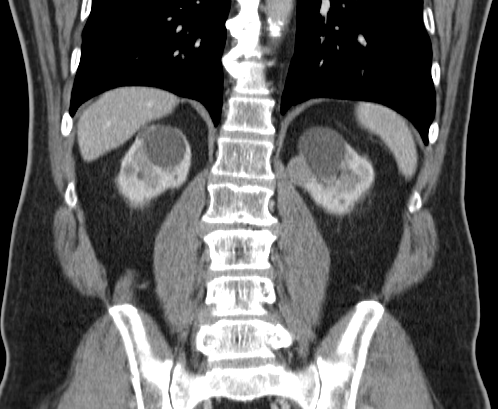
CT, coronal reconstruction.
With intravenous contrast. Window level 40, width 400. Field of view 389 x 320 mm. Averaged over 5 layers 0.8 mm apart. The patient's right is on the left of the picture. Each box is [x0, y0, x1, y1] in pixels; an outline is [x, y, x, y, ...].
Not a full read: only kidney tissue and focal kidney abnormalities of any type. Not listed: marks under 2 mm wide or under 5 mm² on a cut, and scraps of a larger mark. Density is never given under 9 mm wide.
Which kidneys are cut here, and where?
Right kidney tissue: outline [136, 138, 140, 140, 143, 146, 143, 150, 146, 152, 146, 158, 151, 162, 152, 165, 159, 167, 165, 173, 170, 173, 174, 171, 174, 167, 182, 161, 186, 150, 185, 142, 188, 143, 190, 149, 190, 167, 188, 175, 183, 184, 178, 187, 169, 188, 159, 196, 154, 198, 147, 205, 132, 205, 129, 200, 121, 193, 117, 181, 120, 174, 120, 165]. Left kidney tissue: outline [346, 144, 370, 163, 374, 176, 373, 182, 371, 184, 371, 188, 354, 206, 351, 205, 348, 207, 347, 213, 333, 213, 320, 206, 304, 187, 310, 183, 310, 179, 313, 175, 319, 181, 321, 181, 328, 177, 334, 176, 338, 172, 342, 161, 347, 153].
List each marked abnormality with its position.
The right kidney has a focal abnormality of 10 x 10 mm, lateral interpolar region, at [123, 164, 137, 178]; attenuation near 50 HU, lower than the kidney tissue beside it (about 110 HU).
Focal abnormality of the right kidney, 8 x 7 mm, at [136, 172, 146, 182].
44 x 34 mm focal abnormality of the right kidney, upper pole, outline [152, 125, 179, 129, 184, 137, 186, 151, 183, 160, 179, 165, 177, 165, 174, 168, 175, 171, 171, 173, 164, 173, 158, 167, 151, 165, 151, 163, 145, 157, 146, 153, 143, 151, 143, 147, 138, 138, 137, 129, 140, 127, 150, 127]; average density 10 HU, hypodense to the adjacent parenchyma (110 HU).
Focal abnormality of the right kidney, at [142, 196, 147, 202]; smaller than 5 mm in this plane.
Focal abnormality of the right kidney, at [173, 174, 180, 180]; smaller than 5 mm in this plane.
The left kidney has a focal abnormality of 54 x 40 mm, medial part, outline [322, 126, 329, 127, 342, 136, 347, 148, 346, 158, 335, 176, 324, 179, 323, 181, 318, 181, 314, 176, 313, 176, 308, 186, 294, 186, 288, 174, 287, 167, 289, 161, 296, 156, 299, 156, 301, 159, 303, 158, 299, 151, 298, 143, 304, 131, 313, 127]; average density 15 HU, darker than the nearby kidney tissue (about 80 HU).
Left renal focal abnormality, at [338, 198, 346, 205]; only its edge is cut here.
Left renal focal abnormality, at [347, 204, 354, 212]; smaller than 5 mm in this plane.